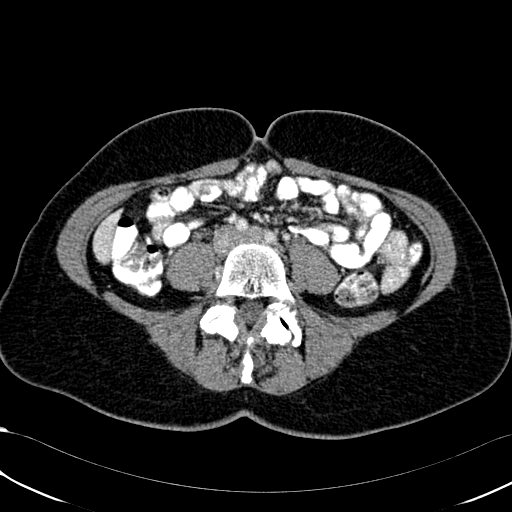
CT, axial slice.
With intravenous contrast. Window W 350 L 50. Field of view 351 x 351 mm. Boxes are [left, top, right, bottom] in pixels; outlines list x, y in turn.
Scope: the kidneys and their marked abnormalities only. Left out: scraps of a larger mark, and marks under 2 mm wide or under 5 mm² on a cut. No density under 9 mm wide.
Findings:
No kidney is on this slice, which lies about 3 cm below the level of the kidneys.